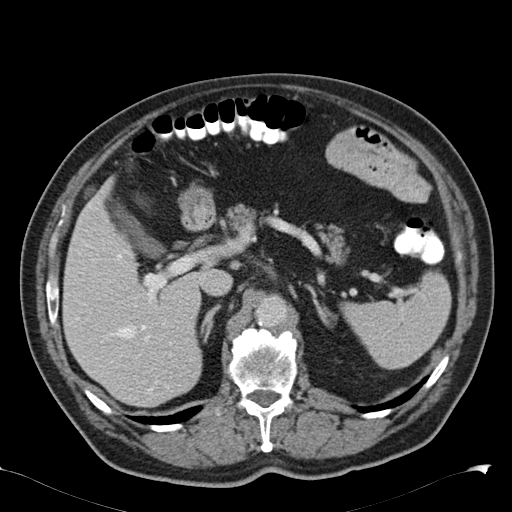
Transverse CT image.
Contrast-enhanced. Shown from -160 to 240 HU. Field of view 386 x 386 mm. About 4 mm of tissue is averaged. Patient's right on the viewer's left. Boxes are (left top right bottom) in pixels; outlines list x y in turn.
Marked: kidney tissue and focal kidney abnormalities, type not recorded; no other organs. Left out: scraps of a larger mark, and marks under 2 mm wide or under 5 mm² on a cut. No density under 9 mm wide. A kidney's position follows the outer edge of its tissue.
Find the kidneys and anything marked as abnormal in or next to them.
The slice lies above the level of the kidney, by less than 3 cm; no kidney tissue is cut.